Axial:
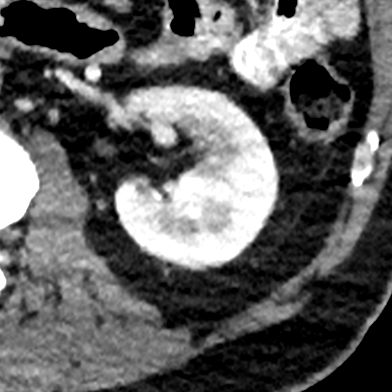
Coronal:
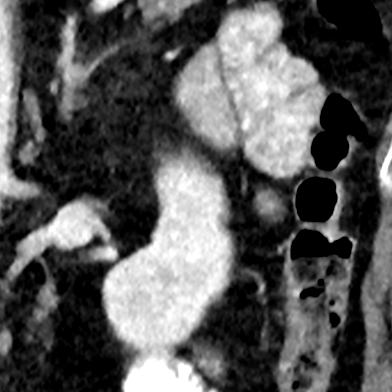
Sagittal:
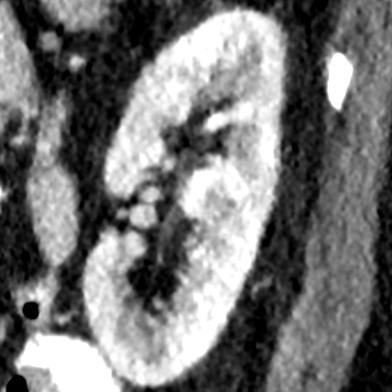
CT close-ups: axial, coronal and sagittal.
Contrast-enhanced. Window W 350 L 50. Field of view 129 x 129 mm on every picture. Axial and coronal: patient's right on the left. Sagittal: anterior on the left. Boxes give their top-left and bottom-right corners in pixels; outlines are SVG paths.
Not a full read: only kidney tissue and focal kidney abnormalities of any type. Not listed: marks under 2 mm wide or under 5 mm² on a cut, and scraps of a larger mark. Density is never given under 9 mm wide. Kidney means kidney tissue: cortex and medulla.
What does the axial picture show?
Left kidney tissue: outline M159 86H202L206 91L222 93L227 100H231L248 115L252 121V125L261 132L262 138L266 140V144L271 153V163L275 167V198L271 202L266 221L262 223L257 234L254 235L252 240L244 246L241 252L234 255L231 260L215 263L213 265L201 266L184 265L171 260H165L163 256H157L149 253L145 249H141L140 246L131 239L126 227L120 222L117 212V203L116 200L113 199V195L117 193L120 181L135 179L140 185L155 187L160 193L166 194L168 187H171L175 180L183 175L186 169H191L195 165L196 158L200 155V150L195 146L193 139L180 128L149 123L145 120H123L120 117L122 101H125L129 94L137 91H148L150 87Z.
No abnormality is recorded in the left kidney on this cut.
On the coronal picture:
Left kidney tissue: outline M165 161H196L219 180L225 203V227L229 234L232 250L229 275L222 291L205 309L199 324L176 347L162 351L131 350L121 344L108 323L104 312L102 285L109 270L114 265L141 250L153 238L159 219V200L154 179Z.
No abnormality is recorded in the left kidney on this cut.
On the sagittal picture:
Left kidney tissue: outline M234 8H244L270 16L278 26L281 35L283 77L281 114L279 118V167L270 210L264 220L260 240L256 245L253 263L248 275L243 281L240 293L224 325L204 354L186 373L169 383L157 387L137 388L129 384L113 369L96 342L91 327L86 320L84 311V270L86 262L103 233L108 231L113 232L122 244L123 284L130 295L131 301L144 314L151 317L158 316L167 310L178 288L179 280L185 273L188 251L196 240V224L186 217L181 195L188 180L199 175L211 161L224 152V135L216 126L211 124V121L225 112L231 101V98L216 89L214 80L211 77L192 93L166 127L162 138L163 155L158 165L144 179L139 187L118 201H114L102 184L105 154L123 118L132 89L141 74L164 50L174 44L179 38L193 33L217 13Z.
No focal abnormality is marked in the left kidney on this image.